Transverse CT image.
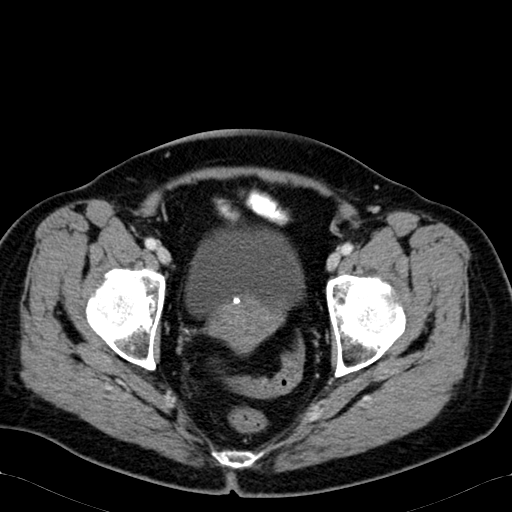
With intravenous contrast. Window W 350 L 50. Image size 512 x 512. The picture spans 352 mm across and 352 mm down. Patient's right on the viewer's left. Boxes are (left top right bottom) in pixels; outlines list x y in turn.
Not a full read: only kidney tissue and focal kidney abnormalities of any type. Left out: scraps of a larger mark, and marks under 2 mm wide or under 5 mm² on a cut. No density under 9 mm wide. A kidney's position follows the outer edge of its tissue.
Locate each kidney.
The slice lies below the level of the kidney, by about 14 cm; no kidney tissue is cut.
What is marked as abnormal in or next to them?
None.